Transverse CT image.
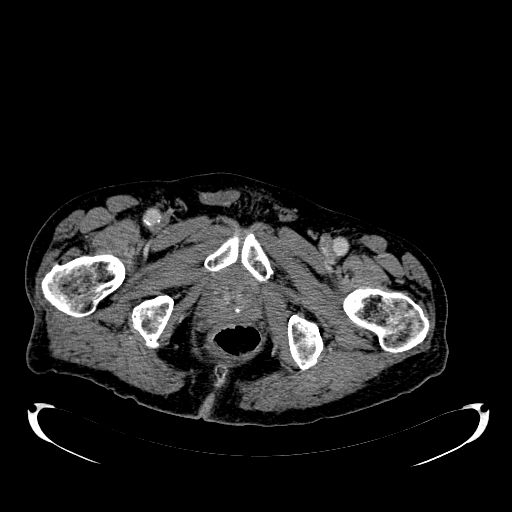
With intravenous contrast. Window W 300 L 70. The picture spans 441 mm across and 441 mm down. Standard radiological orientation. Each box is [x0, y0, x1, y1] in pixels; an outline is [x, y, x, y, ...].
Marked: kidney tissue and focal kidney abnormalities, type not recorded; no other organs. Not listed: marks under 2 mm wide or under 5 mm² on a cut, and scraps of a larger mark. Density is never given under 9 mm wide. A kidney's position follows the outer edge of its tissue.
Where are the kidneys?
This slice is roughly 16 cm below the level of the kidneys and shows no kidney.
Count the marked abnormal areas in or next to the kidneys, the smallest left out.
None.